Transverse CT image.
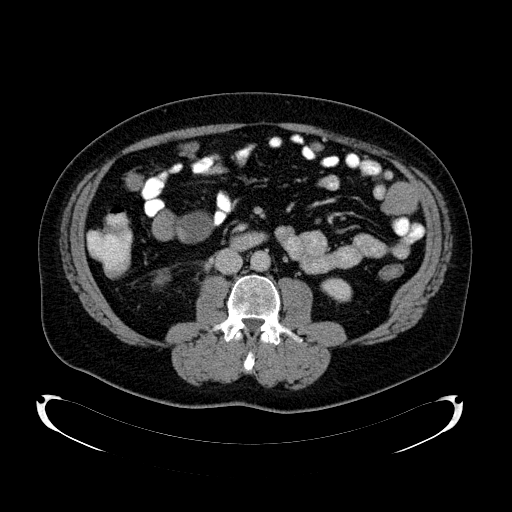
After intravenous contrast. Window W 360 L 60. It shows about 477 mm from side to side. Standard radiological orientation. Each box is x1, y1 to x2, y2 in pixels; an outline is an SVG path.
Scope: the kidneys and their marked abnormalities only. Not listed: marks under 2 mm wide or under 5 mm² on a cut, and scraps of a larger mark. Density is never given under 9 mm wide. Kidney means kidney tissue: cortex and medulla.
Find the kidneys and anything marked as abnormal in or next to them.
The right renal parenchyma is at x1=154 y1=272 x2=169 y2=286. Left kidney tissue: x1=320 y1=278 x2=353 y2=303, cut through its lower third.
No lesion is recorded in either kidney on this cut.